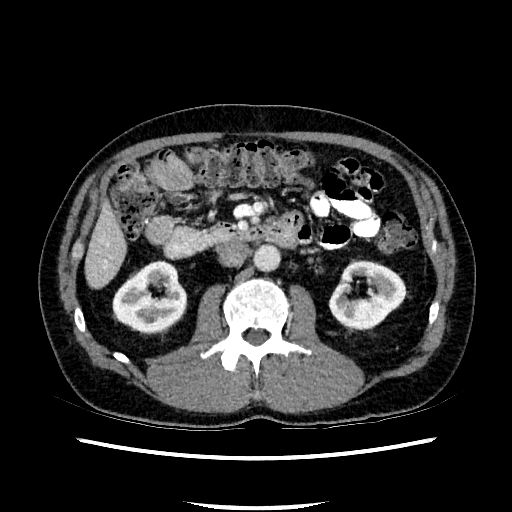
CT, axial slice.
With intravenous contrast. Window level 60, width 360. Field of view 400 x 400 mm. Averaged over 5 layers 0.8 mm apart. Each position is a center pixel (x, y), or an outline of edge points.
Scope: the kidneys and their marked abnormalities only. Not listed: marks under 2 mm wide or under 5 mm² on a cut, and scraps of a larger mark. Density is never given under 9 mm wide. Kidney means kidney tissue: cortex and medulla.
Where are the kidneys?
Right kidney tissue: outline (154, 262) (166, 262) (172, 265) (177, 270) (178, 282) (186, 293) (186, 308) (180, 319) (176, 321) (172, 326) (170, 326) (168, 329) (164, 330) (163, 332) (155, 334) (146, 334) (140, 332) (139, 330) (133, 329) (131, 326) (123, 324) (121, 321) (116, 319) (114, 314) (113, 300) (116, 292) (129, 279) (139, 273) (147, 265) (153, 264). Left kidney tissue: outline (353, 261) (371, 261) (375, 262) (376, 264) (385, 266) (386, 268) (398, 274) (406, 288) (406, 296) (404, 297) (401, 305) (395, 308) (393, 311) (391, 311) (383, 321) (381, 321) (378, 325) (371, 329) (348, 328) (347, 326) (340, 323) (330, 310) (330, 297) (332, 296) (335, 288) (342, 282) (344, 269).
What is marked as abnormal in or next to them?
No focal abnormality is marked in either kidney on this image.